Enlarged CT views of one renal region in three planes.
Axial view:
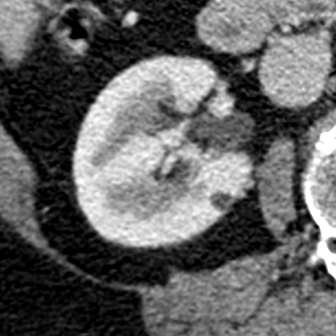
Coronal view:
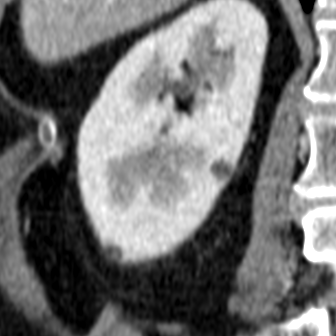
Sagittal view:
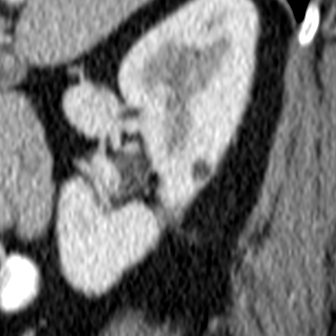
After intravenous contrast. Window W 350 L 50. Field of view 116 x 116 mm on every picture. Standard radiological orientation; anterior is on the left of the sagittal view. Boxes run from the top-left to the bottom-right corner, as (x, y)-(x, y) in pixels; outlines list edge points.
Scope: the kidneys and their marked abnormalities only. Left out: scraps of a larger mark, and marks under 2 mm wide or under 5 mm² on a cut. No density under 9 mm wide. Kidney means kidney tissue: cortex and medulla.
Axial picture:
Right kidney tissue: (71, 53)-(254, 250), at the level of its middle third.
- 8 x 8 mm lesion of the right kidney, posteromedial part, at (208, 188)-(234, 214).
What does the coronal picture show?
Right kidney tissue: outline (209, 0) (247, 0) (249, 4) (256, 9) (266, 27) (267, 51) (262, 61) (258, 85) (258, 97) (252, 109) (249, 128) (246, 140) (242, 146) (240, 158) (233, 166) (220, 159) (214, 162) (211, 171) (213, 175) (222, 182) (221, 190) (216, 196) (211, 211) (201, 226) (196, 229) (186, 241) (177, 247) (172, 253) (161, 255) (156, 258) (150, 258) (145, 262) (121, 263) (121, 248) (111, 243) (105, 243) (98, 236) (92, 220) (85, 209) (82, 187) (78, 177) (78, 135) (82, 131) (85, 116) (100, 96) (100, 92) (105, 82) (113, 70) (119, 65) (120, 61) (138, 43) (142, 42) (150, 34) (156, 33) (163, 26) (173, 23) (178, 18) (186, 15) (191, 9) (201, 6).
- 8 x 7 mm lesion of the right kidney, lateral lower third, at (99, 241)-(124, 268).
- 8 x 7 mm lesion of the right kidney, medial middle third, at (209, 157)-(235, 183).
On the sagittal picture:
Right kidney tissue: in two parts, outline (74, 177) (81, 177) (89, 184) (91, 187) (90, 191) (107, 208) (123, 207) (128, 203) (141, 203) (150, 211) (156, 212) (159, 220) (156, 237) (145, 253) (123, 271) (108, 288) (95, 294) (76, 287) (67, 278) (61, 258) (58, 232) (61, 197) (65, 185) and outline (192, 0) (248, 0) (257, 13) (258, 36) (253, 53) (249, 90) (232, 141) (216, 168) (210, 168) (207, 162) (203, 159) (195, 162) (191, 170) (191, 174) (200, 183) (196, 192) (181, 210) (168, 211) (164, 202) (163, 184) (149, 163) (145, 137) (138, 128) (138, 112) (141, 110) (131, 107) (123, 95) (120, 88) (120, 69) (123, 62) (147, 34) (156, 26) (163, 24) (169, 17) (173, 16).
8 x 6 mm lesion of the right kidney, posterior middle third, at (189, 157)-(213, 183).
Axial (208, 188)-(234, 214), coronal (209, 157)-(235, 183) and sagittal (189, 157)-(213, 183) show the same lesion: right kidney, posteromedial middle third, transverse 8 mm, AP 8 mm, craniocaudal 8 mm.